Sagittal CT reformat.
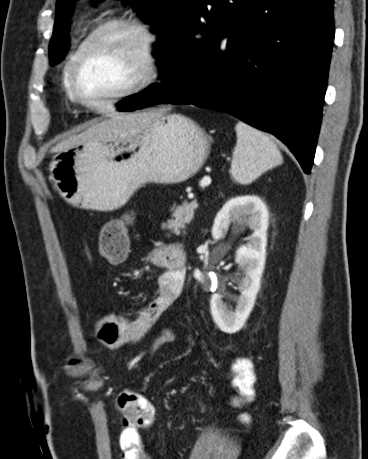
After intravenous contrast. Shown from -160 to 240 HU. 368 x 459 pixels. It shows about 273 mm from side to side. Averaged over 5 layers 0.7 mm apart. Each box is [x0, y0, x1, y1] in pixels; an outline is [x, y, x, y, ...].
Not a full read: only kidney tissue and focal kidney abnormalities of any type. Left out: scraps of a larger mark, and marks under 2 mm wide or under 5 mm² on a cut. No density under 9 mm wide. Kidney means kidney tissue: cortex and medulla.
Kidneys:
Left kidney tissue: outline [242, 195, 256, 195, 261, 198, 266, 204, 269, 213, 269, 224, 267, 228, 266, 260, 263, 269, 261, 285, 254, 307, 244, 326, 235, 333, 227, 334, 217, 328, 213, 321, 210, 309, 210, 300, 212, 295, 224, 295, 226, 297, 225, 300, 230, 308, 233, 309, 236, 306, 237, 299, 240, 294, 238, 286, 240, 280, 243, 277, 243, 273, 239, 269, 236, 262, 236, 252, 247, 241, 247, 238, 251, 234, 252, 231, 246, 226, 236, 226, 233, 223, 232, 223, 228, 227, 224, 236, 221, 239, 214, 239, 212, 237, 212, 226, 215, 221, 216, 215, 223, 205, 229, 199].
The left kidney shows no marked abnormality here.